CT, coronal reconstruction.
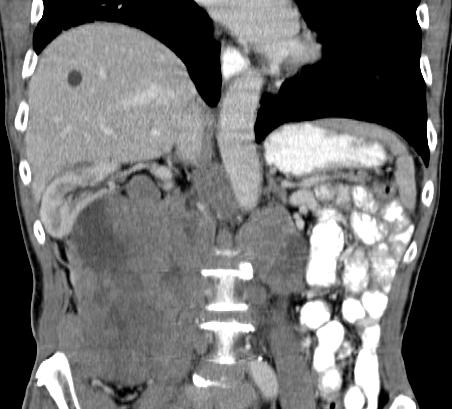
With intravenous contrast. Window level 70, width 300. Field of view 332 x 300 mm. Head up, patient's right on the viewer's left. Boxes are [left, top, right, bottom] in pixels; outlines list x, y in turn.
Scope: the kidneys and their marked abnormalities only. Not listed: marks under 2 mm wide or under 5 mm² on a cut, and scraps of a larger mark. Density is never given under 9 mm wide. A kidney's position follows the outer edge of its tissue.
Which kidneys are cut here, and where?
Right kidney tissue: outline [99, 163, 108, 163, 113, 167, 118, 168, 113, 171, 110, 175, 112, 185, 107, 186, 107, 197, 101, 198, 82, 211, 73, 229, 64, 239, 56, 239, 52, 237, 40, 218, 40, 202, 44, 193, 50, 184, 60, 176, 65, 171, 66, 168, 72, 165]. The left kidney is not seen on this cut.
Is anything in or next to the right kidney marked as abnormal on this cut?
No. No focal abnormality is recorded in the right kidney on this cut.
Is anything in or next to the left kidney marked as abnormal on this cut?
No.